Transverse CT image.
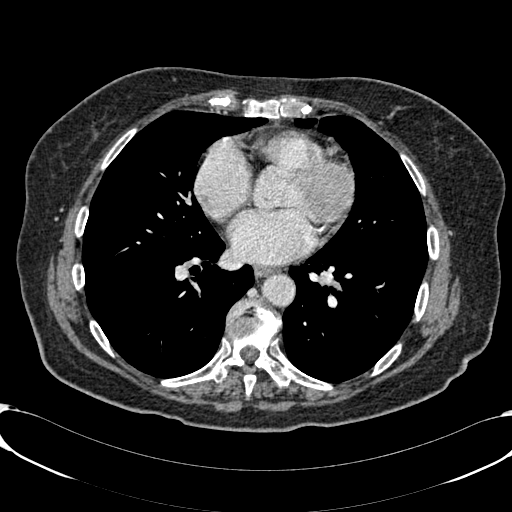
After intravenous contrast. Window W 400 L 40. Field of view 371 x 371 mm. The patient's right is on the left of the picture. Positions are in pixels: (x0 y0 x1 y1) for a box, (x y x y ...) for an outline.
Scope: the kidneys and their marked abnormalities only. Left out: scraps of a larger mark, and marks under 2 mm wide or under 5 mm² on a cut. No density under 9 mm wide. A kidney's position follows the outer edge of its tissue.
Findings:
This slice is about 8 cm above the level of the kidneys and shows no kidney.